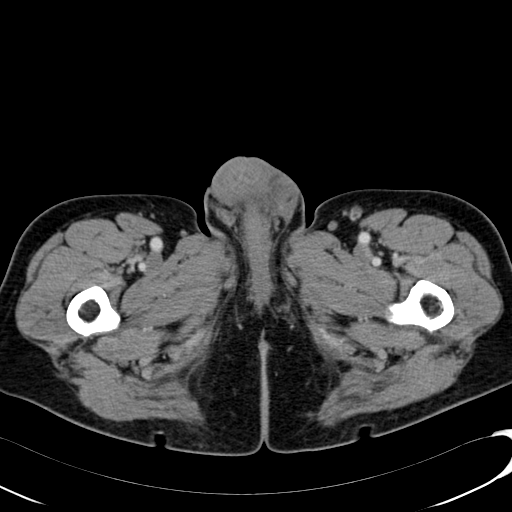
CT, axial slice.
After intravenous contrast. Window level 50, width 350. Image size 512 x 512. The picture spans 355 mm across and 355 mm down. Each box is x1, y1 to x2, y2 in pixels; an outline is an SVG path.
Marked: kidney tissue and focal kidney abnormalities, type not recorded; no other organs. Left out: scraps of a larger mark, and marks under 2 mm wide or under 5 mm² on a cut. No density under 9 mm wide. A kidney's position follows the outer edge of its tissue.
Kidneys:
No kidney is on this slice, which lies roughly 24 cm below the level of the kidneys.